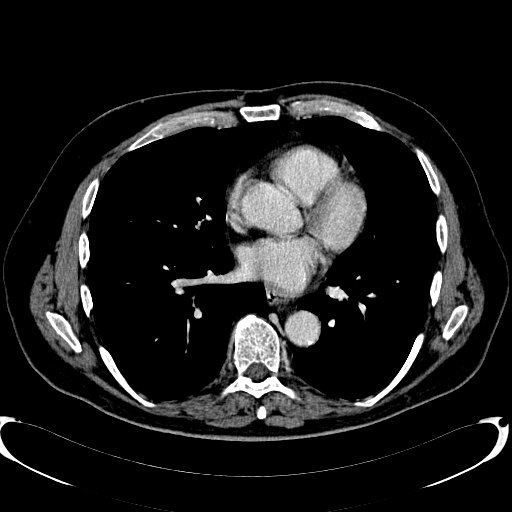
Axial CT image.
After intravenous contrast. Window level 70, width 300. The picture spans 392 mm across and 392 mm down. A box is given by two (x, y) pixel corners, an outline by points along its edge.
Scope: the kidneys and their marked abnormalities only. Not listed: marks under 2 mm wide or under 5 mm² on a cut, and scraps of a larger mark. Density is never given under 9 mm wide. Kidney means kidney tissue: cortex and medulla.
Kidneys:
No kidney is on this slice, which lies roughly 12 cm above the level of the kidneys.